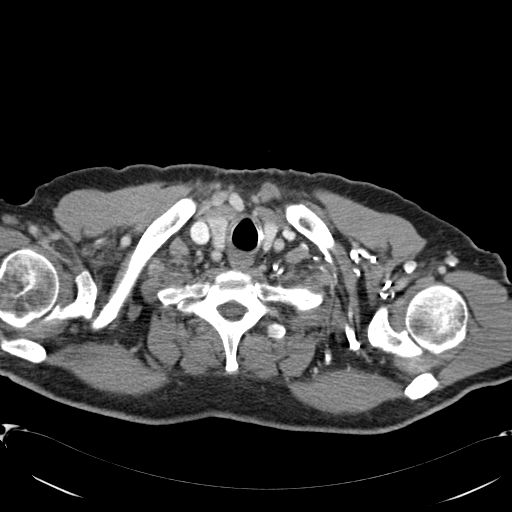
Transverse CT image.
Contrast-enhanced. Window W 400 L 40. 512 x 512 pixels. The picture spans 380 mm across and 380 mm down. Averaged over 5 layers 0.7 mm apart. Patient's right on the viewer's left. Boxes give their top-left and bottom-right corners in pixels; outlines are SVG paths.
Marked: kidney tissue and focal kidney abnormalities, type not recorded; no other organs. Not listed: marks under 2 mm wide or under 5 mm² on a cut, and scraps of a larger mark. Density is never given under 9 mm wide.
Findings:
This slice is roughly 29 cm above the level of the kidney and shows no kidney.